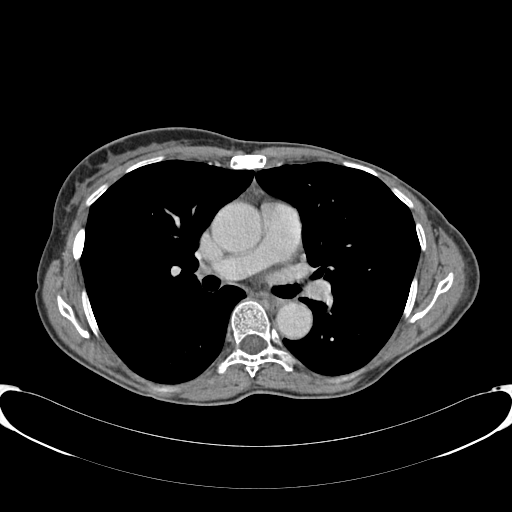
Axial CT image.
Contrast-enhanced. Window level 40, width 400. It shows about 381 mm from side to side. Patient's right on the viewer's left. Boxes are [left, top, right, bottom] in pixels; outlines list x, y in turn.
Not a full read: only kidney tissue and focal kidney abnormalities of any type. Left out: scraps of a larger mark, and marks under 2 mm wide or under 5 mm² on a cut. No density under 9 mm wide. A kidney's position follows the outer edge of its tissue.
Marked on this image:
The slice lies above the level of the kidneys, by roughly 13 cm; no kidney tissue is cut.